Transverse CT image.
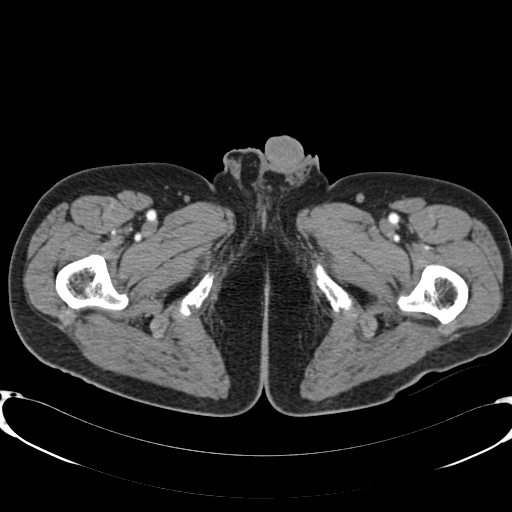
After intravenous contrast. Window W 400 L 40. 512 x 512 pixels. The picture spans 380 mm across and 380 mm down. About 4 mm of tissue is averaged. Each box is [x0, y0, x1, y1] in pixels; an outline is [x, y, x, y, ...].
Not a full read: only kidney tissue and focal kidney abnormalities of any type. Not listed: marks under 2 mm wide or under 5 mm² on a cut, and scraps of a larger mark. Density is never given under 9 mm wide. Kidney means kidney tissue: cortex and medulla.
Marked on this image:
The slice lies below the level of the kidneys, by about 27 cm; no kidney tissue is cut.